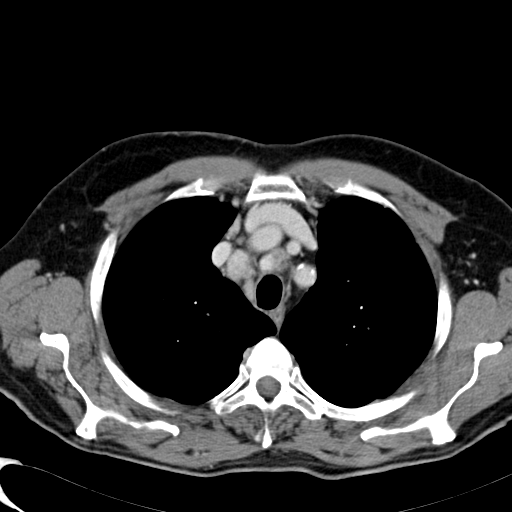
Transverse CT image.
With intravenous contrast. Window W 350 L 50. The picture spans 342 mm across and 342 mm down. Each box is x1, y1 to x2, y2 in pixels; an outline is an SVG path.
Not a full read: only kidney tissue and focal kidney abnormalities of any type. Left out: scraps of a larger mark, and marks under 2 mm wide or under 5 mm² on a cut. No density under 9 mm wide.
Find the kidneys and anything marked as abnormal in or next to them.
No kidney is on this slice, which lies about 22 cm above the level of the kidneys.